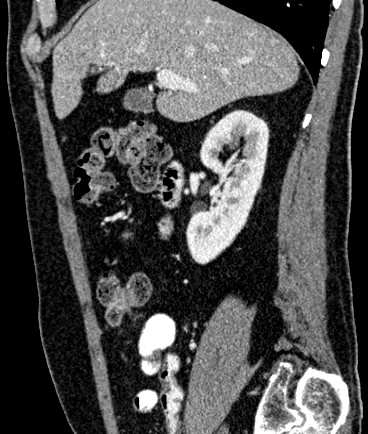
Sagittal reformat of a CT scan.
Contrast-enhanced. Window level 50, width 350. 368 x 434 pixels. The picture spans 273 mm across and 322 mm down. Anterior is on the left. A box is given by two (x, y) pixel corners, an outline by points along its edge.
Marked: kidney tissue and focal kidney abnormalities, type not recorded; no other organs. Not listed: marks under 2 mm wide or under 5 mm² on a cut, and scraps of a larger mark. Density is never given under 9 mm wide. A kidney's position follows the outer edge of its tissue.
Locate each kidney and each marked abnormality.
Right kidney tissue: (184, 108)-(271, 268).
No focal abnormality is marked in the right kidney on this image.